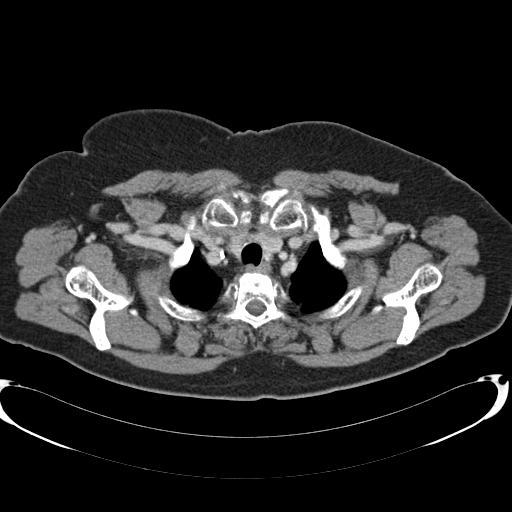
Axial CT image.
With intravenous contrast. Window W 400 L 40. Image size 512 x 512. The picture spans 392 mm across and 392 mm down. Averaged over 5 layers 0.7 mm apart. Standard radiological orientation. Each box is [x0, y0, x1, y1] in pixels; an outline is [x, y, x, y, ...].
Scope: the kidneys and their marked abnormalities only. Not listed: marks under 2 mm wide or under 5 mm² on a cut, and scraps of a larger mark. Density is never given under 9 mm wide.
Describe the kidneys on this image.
This slice is roughly 21 cm above the level of the kidneys and shows no kidney.